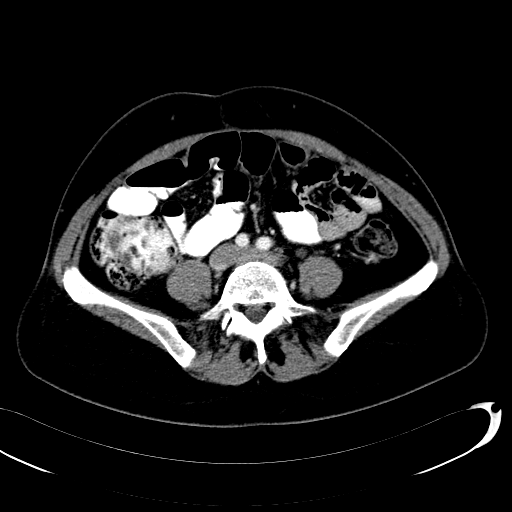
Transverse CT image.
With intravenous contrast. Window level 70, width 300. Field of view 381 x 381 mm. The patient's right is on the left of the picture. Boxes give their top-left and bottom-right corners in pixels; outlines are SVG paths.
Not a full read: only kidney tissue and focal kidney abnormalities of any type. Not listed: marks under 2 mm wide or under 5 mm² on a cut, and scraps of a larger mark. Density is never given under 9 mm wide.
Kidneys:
The slice lies below the level of the kidneys, by about 3 cm; no kidney tissue is cut.